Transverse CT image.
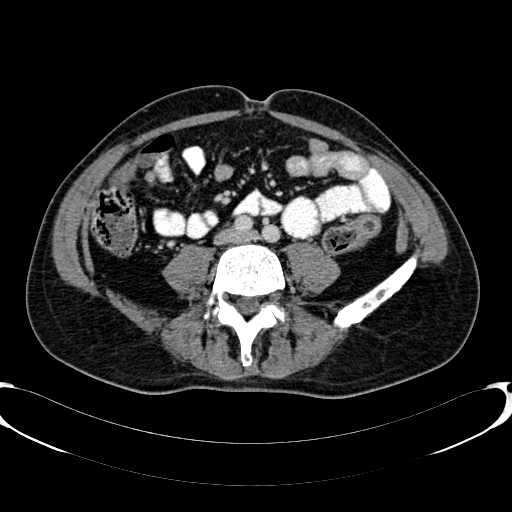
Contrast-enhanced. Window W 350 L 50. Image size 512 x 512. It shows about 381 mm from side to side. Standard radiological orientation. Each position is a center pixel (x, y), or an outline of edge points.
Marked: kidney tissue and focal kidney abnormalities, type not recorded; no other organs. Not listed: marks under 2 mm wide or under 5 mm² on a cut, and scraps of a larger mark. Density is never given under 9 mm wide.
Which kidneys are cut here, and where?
This slice is about 3 cm below the level of the kidneys and shows no kidney.
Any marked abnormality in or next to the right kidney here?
No.
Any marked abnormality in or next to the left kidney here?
No.